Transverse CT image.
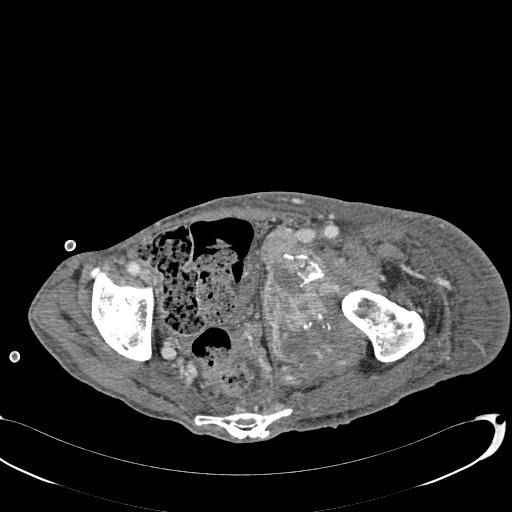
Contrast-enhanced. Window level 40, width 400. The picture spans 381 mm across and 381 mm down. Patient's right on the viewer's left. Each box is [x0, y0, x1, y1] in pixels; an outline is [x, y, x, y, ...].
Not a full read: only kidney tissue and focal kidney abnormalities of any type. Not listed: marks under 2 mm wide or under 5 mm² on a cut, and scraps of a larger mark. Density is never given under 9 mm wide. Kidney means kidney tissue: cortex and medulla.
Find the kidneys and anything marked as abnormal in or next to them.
No kidney is on this slice, which lies roughly 10 cm below the level of the kidney.